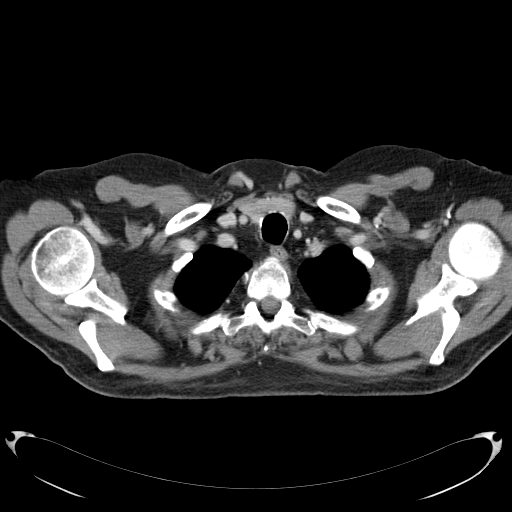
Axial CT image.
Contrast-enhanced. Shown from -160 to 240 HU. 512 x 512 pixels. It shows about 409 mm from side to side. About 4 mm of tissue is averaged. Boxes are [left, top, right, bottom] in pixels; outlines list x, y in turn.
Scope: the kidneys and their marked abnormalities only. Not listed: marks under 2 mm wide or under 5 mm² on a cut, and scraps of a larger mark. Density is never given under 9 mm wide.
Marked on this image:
This slice is roughly 24 cm above the level of the kidneys and shows no kidney.